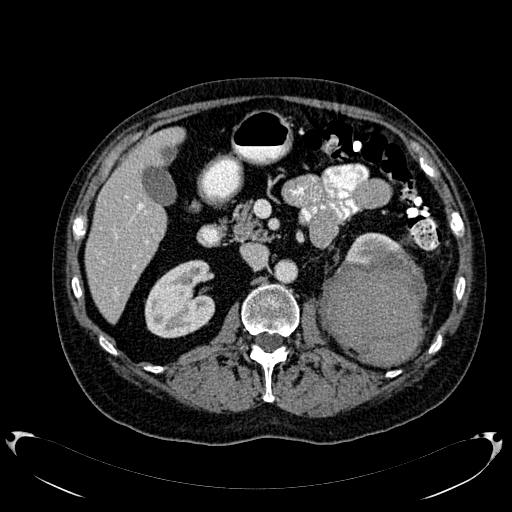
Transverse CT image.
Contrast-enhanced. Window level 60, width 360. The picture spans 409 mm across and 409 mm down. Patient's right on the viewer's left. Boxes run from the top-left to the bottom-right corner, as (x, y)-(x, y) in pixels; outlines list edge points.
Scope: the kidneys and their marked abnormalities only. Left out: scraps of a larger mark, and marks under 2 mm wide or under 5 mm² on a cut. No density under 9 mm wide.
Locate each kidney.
Right kidney tissue: outline (194, 260) (200, 260) (201, 262) (207, 263) (209, 265) (210, 271) (213, 273) (213, 277) (205, 279) (194, 286) (192, 290) (192, 298) (194, 299) (199, 295) (207, 295) (208, 297) (212, 298) (214, 302) (213, 315) (207, 323) (202, 327) (196, 329) (194, 332) (181, 335) (180, 337) (175, 338) (159, 337) (157, 334) (151, 332) (148, 328) (145, 318) (146, 300) (148, 299) (151, 289) (158, 282) (158, 280) (170, 270) (178, 267) (180, 264) (193, 262); the slice crosses its interpolar region. Left kidney tissue: outline (367, 233) (377, 233) (386, 235) (387, 237) (392, 239) (394, 242) (401, 245) (404, 251) (400, 249) (381, 249) (372, 256) (369, 263) (366, 264) (347, 261) (346, 260) (347, 254) (349, 249) (352, 247) (353, 243) (356, 241) (359, 235).
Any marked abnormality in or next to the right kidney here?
No. No focal abnormality is recorded in the right kidney on this cut.
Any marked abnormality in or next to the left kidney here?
Yes. The left kidney has a focal abnormality of 96 by 86 mm, outline (380, 249) (401, 249) (412, 259) (416, 265) (416, 268) (424, 276) (426, 281) (426, 297) (425, 295) (424, 301) (422, 298) (421, 301) (421, 327) (423, 330) (422, 339) (419, 341) (416, 353) (411, 360) (404, 364) (396, 365) (393, 367) (373, 367) (370, 364) (365, 364) (362, 362) (359, 358) (359, 352) (355, 349) (350, 349) (343, 345) (340, 345) (335, 341) (333, 334) (330, 331) (328, 332) (328, 329) (321, 319) (321, 302) (324, 293) (324, 284) (338, 272) (337, 270) (346, 260) (365, 264) (368, 263) (371, 256); attenuation near 60 HU, lower than the kidney tissue beside it (about 105 HU).